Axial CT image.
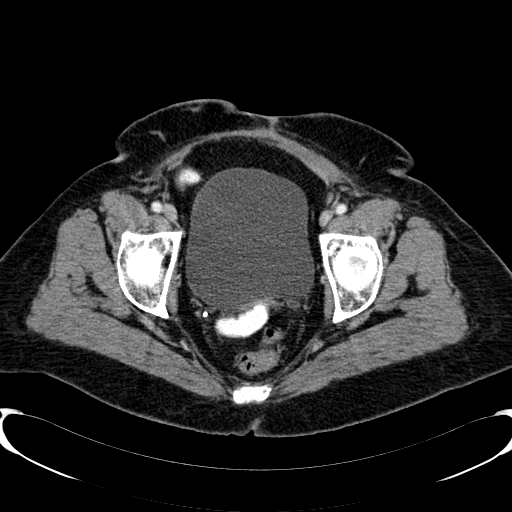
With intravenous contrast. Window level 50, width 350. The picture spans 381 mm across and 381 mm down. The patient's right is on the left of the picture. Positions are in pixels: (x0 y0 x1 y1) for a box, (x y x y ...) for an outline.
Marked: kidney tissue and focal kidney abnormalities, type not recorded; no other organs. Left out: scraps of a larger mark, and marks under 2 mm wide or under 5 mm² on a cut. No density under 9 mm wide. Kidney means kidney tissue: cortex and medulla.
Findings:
No kidney is on this slice, which lies about 14 cm below the level of the kidneys.